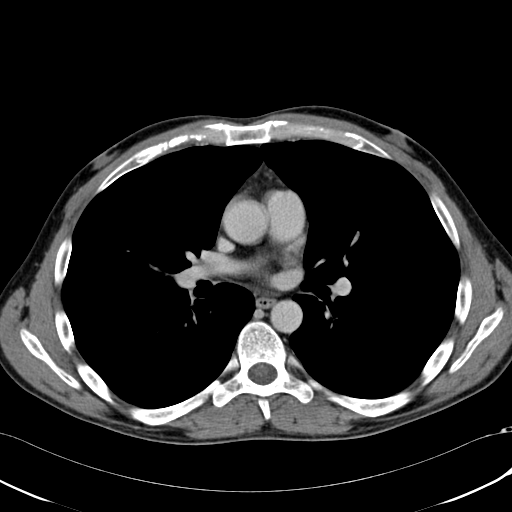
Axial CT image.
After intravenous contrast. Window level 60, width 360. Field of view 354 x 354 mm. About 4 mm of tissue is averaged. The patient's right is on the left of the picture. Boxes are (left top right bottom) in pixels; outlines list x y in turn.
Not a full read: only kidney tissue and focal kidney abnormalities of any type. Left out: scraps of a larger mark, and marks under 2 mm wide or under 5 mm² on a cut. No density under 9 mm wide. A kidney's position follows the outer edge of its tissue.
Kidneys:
The slice lies above the level of the kidneys, by roughly 16 cm; no kidney tissue is cut.